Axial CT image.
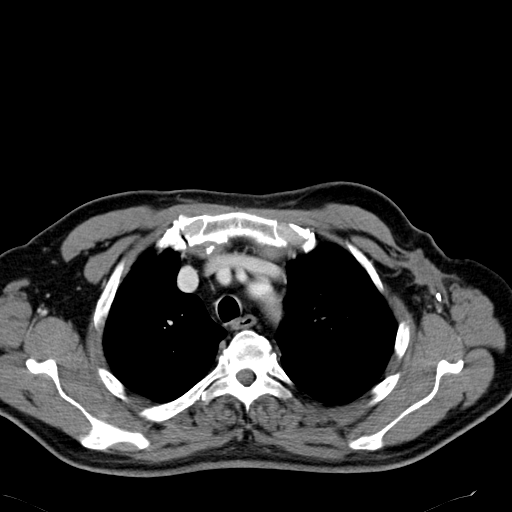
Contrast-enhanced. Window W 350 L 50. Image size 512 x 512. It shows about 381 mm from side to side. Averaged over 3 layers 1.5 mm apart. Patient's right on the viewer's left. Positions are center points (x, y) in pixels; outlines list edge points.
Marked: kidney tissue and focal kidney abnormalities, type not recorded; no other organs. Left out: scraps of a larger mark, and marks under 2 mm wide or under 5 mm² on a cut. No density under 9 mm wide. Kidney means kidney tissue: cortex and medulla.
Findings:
The slice lies above the level of the kidneys, by about 21 cm; no kidney tissue is cut.